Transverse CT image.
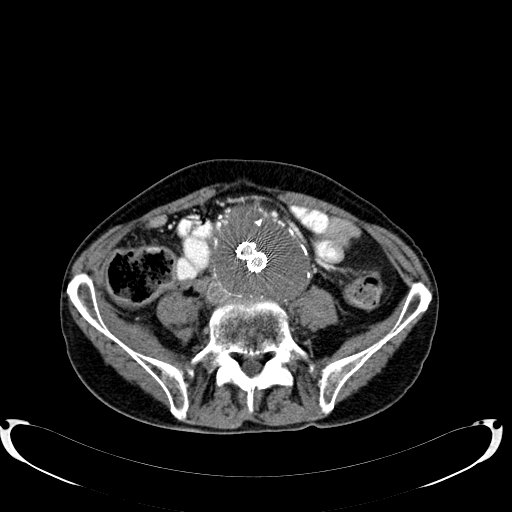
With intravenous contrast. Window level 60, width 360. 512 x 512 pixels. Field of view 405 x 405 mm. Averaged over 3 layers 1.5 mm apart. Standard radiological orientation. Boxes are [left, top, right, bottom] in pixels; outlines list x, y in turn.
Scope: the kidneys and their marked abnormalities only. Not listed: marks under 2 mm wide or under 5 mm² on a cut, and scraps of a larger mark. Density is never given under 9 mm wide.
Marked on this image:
The slice lies below the level of the kidney, by roughly 3 cm; no kidney tissue is cut.